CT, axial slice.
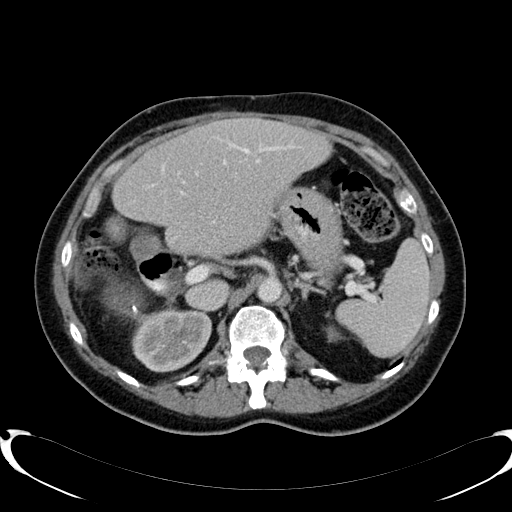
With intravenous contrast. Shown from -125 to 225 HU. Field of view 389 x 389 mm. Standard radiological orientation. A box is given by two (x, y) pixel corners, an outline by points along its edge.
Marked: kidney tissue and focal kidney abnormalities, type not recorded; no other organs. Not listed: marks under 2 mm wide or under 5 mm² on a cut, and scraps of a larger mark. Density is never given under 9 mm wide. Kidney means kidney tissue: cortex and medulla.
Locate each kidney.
The right renal parenchyma is at (131, 308)-(214, 375), at the level of its upper third. The left renal parenchyma is at (323, 324)-(342, 343).
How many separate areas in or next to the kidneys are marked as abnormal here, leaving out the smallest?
None.
No focal abnormality is recorded in either kidney on this cut.